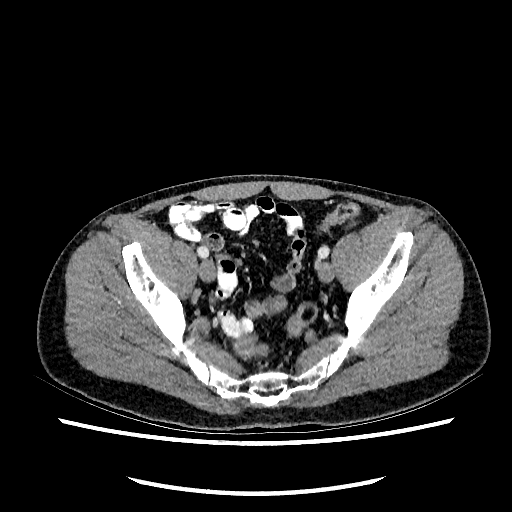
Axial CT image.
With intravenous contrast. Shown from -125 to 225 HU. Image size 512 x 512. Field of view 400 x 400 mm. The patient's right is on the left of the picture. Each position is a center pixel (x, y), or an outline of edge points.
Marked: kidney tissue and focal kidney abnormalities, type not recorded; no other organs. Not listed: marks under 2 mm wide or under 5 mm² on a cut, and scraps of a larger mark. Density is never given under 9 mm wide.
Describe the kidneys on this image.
The slice lies below the level of the kidneys, by about 13 cm; no kidney tissue is cut.